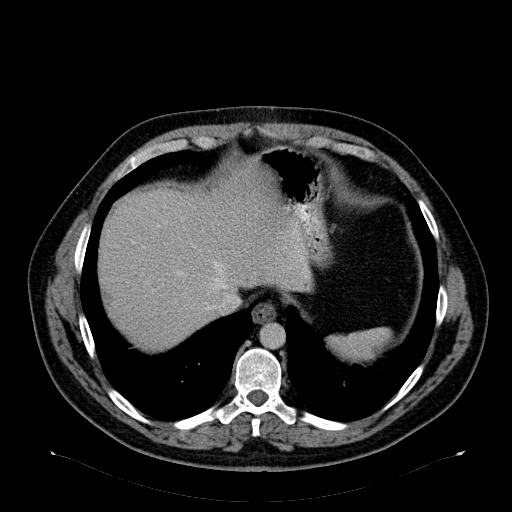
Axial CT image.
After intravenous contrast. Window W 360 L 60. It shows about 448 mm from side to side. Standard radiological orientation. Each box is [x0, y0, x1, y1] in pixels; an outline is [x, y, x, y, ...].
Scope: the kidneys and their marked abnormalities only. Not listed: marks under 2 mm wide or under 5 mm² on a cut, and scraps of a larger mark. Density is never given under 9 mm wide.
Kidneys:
No kidney is on this slice, which lies about 6 cm above the level of the kidneys.